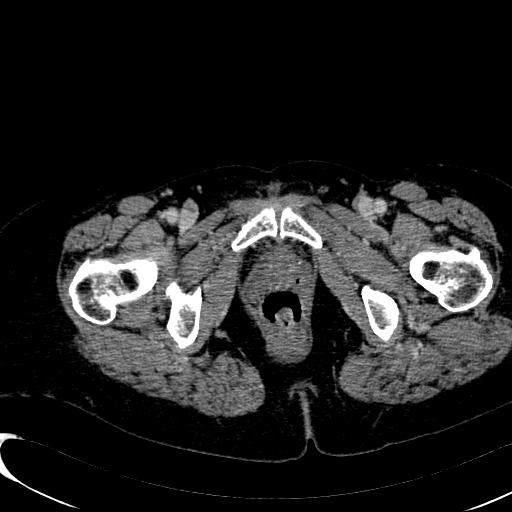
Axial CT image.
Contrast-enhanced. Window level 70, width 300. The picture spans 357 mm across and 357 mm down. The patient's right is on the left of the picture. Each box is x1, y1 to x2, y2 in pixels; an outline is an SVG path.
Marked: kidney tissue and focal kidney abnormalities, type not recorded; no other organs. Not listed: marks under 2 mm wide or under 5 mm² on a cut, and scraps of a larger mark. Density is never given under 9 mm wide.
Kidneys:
This slice is roughly 19 cm below the level of the kidneys and shows no kidney.